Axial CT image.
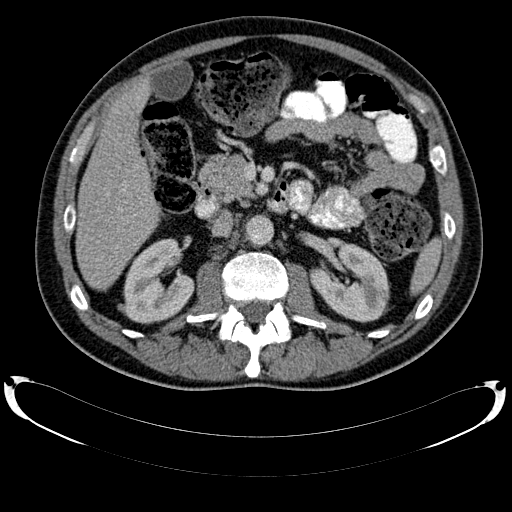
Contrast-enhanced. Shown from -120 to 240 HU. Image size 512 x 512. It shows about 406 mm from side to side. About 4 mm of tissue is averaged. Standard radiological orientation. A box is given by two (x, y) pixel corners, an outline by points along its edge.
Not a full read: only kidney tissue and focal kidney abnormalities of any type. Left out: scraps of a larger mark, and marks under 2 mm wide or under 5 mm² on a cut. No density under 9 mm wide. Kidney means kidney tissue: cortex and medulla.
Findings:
Right kidney tissue: outline (165, 239) (176, 239) (179, 242) (179, 247) (175, 256) (167, 267) (160, 273) (158, 277) (159, 283) (168, 291) (170, 289) (177, 277) (181, 275) (190, 275) (195, 281) (194, 294) (178, 314) (152, 324) (140, 324) (129, 319) (126, 315) (124, 293) (125, 280) (133, 263) (152, 245) (158, 241), at the level of its interpolar region. Left kidney tissue: outline (347, 243) (360, 246) (370, 252) (379, 260) (387, 272) (389, 285) (387, 308) (380, 318) (374, 321) (356, 321) (346, 318) (345, 315) (338, 312) (330, 306) (321, 293) (313, 286) (311, 282) (310, 272) (314, 269) (323, 269) (330, 272) (331, 279) (337, 285) (348, 287) (351, 286) (356, 281) (359, 285) (361, 283) (361, 280) (355, 279) (352, 271) (345, 268) (342, 265) (339, 256) (339, 248); the slice crosses its interpolar region.
- 8 mm lesion of the right kidney, posterolateral part, at (116, 302)-(126, 313).
The left kidney shows no marked lesion here.